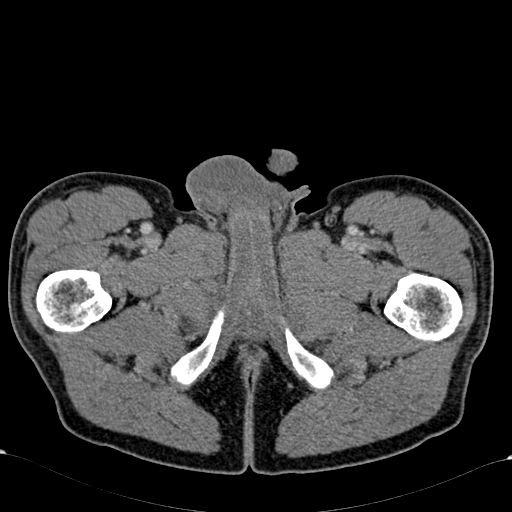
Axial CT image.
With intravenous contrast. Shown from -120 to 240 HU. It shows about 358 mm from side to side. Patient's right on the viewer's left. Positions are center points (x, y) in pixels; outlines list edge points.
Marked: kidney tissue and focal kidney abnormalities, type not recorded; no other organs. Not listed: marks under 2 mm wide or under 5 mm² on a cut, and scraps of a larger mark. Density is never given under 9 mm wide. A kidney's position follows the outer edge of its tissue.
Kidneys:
No kidney is on this slice, which lies about 23 cm below the level of the kidney.